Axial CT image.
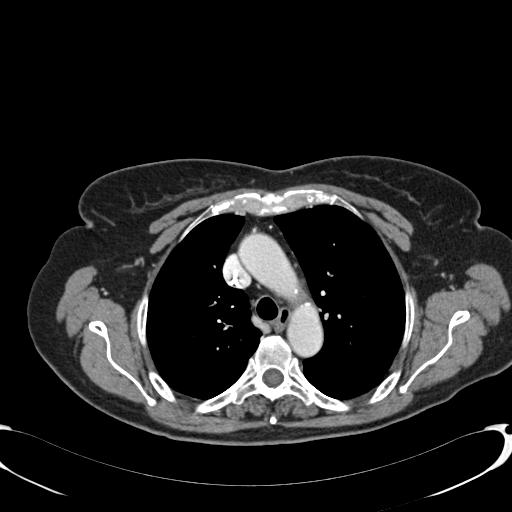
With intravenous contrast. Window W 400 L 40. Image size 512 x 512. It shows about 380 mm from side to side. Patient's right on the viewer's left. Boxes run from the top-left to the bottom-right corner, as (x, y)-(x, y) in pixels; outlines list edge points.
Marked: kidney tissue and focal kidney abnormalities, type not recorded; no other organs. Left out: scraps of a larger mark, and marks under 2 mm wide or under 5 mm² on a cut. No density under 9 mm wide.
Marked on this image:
No kidney is on this slice, which lies roughly 18 cm above the level of the kidneys.